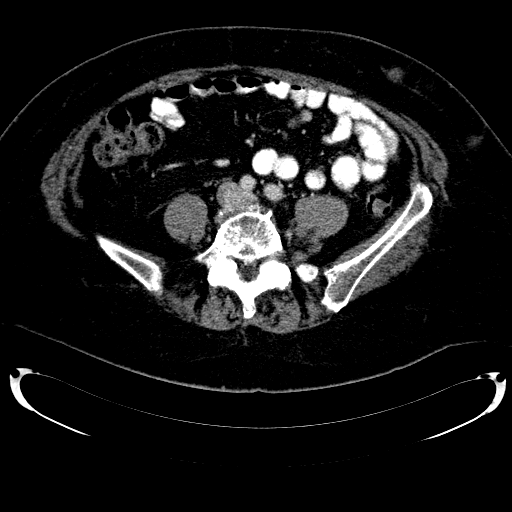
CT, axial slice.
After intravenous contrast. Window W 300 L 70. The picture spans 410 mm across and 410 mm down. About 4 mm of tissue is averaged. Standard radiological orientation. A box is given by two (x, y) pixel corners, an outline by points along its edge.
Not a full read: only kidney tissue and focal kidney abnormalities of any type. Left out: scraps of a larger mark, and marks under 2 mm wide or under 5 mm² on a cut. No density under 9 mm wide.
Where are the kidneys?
The slice lies below the level of the kidney, by less than 3 cm; no kidney tissue is cut.
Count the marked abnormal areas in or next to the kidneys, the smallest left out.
None.